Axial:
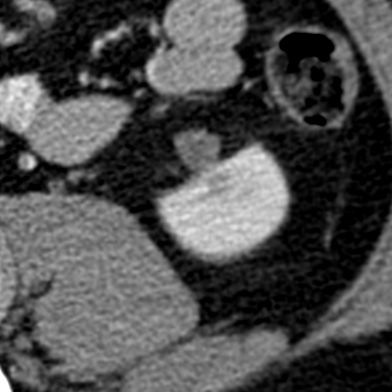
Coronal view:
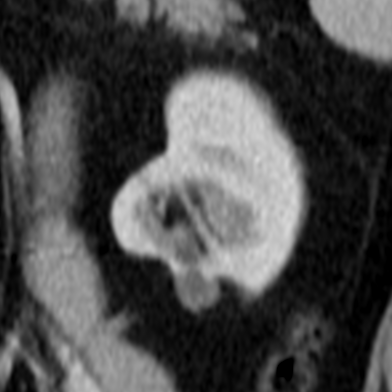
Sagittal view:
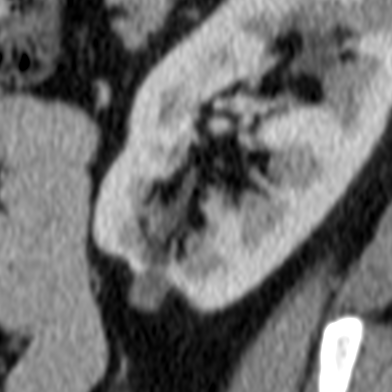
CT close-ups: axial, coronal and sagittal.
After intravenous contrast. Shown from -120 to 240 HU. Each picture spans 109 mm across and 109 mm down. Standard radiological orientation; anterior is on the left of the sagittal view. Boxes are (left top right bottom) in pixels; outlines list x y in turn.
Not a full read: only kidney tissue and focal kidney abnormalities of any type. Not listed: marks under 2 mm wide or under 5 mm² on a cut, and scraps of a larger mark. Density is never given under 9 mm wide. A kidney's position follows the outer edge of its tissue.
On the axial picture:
Left kidney tissue: outline (244 145 261 145 262 149 268 150 272 159 280 164 280 169 285 177 286 189 291 192 291 202 286 205 285 216 280 227 275 229 268 241 256 246 253 251 247 254 234 254 231 257 204 257 190 251 187 246 179 243 179 238 171 232 168 224 163 221 163 216 160 213 160 197 164 193 180 190 182 185 189 184 192 178 200 173 200 168 210 163 214 158 219 157 222 161 225 156 238 153), at the level of its lower third.
| Finding | Site and notes | Size | Density | Location |
|---|---|---|---|---|
| focal abnormality, left kidney | anteromedial part | 13 x 10 mm | mean about 25 HU, darker than the nearby kidney tissue (about 115 HU) | (172 128 221 168) |
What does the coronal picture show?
Left kidney tissue: outline (193 74 220 74 225 78 237 79 245 83 270 109 290 147 301 178 302 219 298 225 293 248 280 274 259 293 245 293 240 288 227 282 216 284 203 280 193 270 179 281 172 274 170 268 160 260 146 259 129 253 113 230 113 202 134 175 165 150 169 128 167 104 170 94 178 82).
| Finding | Site and notes | Size | Density | Location |
|---|---|---|---|---|
| focal abnormality, left kidney | medial lower third | 12 x 12 mm | - | (173 267 220 315) |
| focal abnormality, left kidney | - | 9 x 6 mm | - | (176 230 201 268) |
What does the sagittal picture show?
Left kidney tissue: outline (229 0 391 0 391 105 384 133 333 208 325 215 314 231 309 233 304 241 297 245 281 264 245 296 237 299 229 307 212 313 204 313 196 309 178 289 164 285 164 278 161 274 162 267 180 255 184 251 185 245 203 231 205 205 209 198 218 195 229 203 235 202 247 194 259 181 267 170 262 142 264 128 275 115 296 103 319 101 323 95 324 81 328 74 348 57 351 41 351 31 346 27 324 22 317 26 292 25 272 41 268 50 267 65 261 75 236 83 212 101 202 105 195 133 187 144 176 148 174 165 153 192 151 203 160 217 160 230 146 236 145 252 151 268 146 276 136 281 129 268 121 260 106 253 95 238 94 212 99 200 100 190 129 133 134 98 145 78 159 60) (partly outside the picture).
| Finding | Site and notes | Size | Density | Location |
|---|---|---|---|---|
| focal abnormality, left kidney | anterior lower third | 22 x 9 mm | - | outline (150 232 160 232 163 234 163 240 158 246 158 248 162 254 168 257 168 263 163 268 161 272 165 278 164 284 166 290 155 311 147 311 133 306 131 296 134 284 140 280 150 268 145 255 145 235) |
Axial (172 128 221 168), coronal (173 267 220 315) and sagittal (129 230 170 313) show the same focal abnormality: left kidney, anteromedial lower third, 12 x 10 x 22 mm (transverse x AP x craniocaudal).